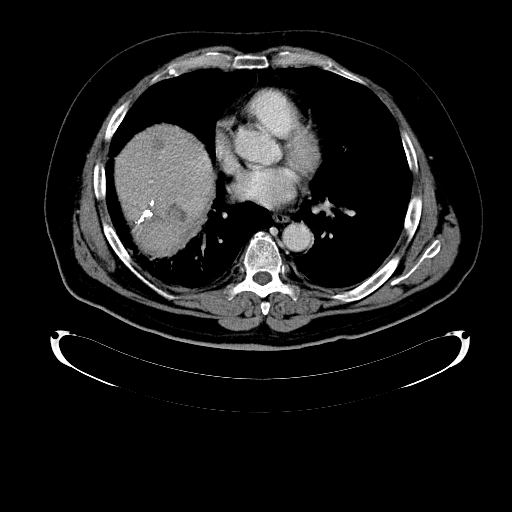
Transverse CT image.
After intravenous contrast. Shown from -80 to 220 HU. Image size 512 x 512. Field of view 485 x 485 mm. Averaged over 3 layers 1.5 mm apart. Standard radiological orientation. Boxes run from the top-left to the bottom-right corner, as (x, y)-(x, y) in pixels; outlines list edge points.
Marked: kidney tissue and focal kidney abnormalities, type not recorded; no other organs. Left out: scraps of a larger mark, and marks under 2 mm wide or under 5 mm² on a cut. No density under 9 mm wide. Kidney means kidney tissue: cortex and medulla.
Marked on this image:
The slice lies above the level of the kidneys, by roughly 11 cm; no kidney tissue is cut.